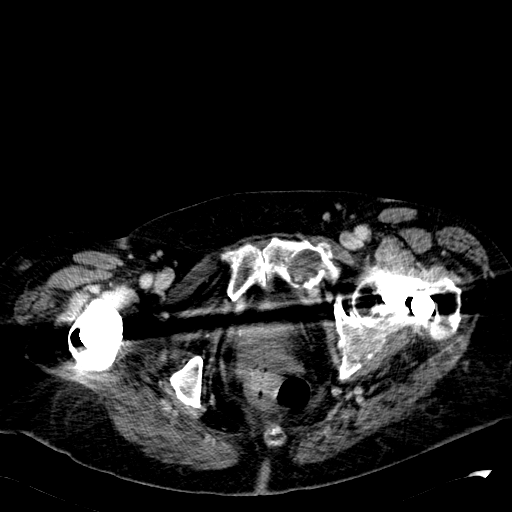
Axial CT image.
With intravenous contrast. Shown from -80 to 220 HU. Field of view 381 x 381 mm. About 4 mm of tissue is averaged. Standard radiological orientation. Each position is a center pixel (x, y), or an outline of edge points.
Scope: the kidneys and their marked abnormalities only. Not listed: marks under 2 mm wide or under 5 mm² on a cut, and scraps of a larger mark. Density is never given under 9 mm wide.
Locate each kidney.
The slice lies below the level of the kidneys, by about 16 cm; no kidney tissue is cut.
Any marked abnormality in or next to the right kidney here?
No.
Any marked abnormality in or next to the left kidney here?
No.